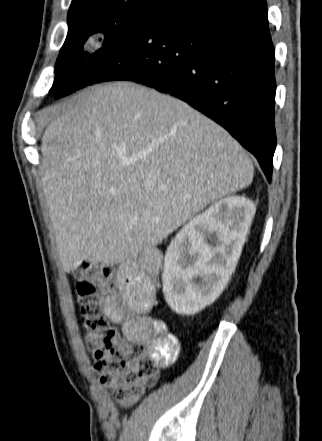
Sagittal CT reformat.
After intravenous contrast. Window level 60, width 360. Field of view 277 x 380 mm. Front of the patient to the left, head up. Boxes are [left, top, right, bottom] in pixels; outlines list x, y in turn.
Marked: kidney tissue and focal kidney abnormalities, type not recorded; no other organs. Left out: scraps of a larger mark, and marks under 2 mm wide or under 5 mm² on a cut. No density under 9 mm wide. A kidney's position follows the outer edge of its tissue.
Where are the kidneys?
Right kidney tissue: outline [227, 197, 247, 197, 249, 200, 252, 200, 255, 204, 255, 214, 251, 219, 249, 232, 246, 242, 242, 248, 241, 256, 237, 261, 227, 286, 211, 305, 209, 305, 195, 315, 179, 315, 170, 308, 164, 298, 163, 268, 165, 253, 170, 242, 186, 223, 188, 223, 192, 218, 200, 214, 215, 202, 223, 200].
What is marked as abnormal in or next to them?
- Focal abnormality of the right kidney, at [218, 208, 228, 213]; only its edge is cut here.